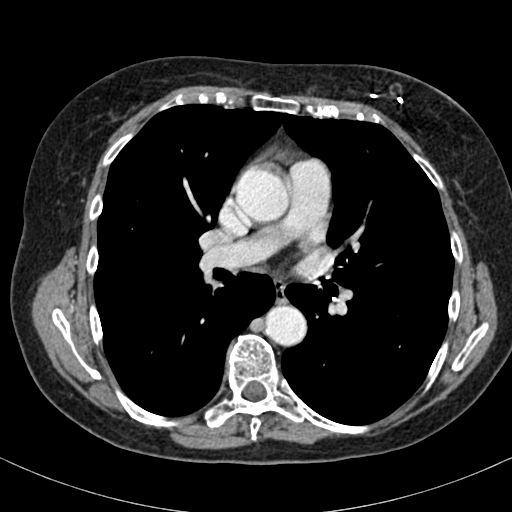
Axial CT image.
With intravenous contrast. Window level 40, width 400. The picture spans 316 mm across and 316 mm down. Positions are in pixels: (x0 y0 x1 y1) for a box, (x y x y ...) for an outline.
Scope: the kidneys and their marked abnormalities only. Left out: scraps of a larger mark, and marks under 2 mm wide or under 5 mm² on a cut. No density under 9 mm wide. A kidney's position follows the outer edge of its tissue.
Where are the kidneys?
No kidney is on this slice, which lies roughly 7 cm above the level of the kidneys.
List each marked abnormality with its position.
None.